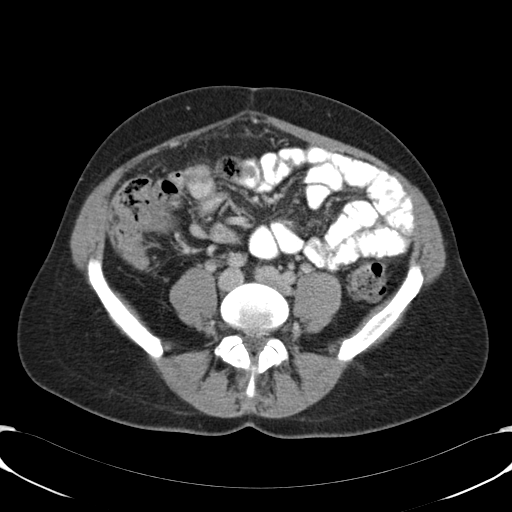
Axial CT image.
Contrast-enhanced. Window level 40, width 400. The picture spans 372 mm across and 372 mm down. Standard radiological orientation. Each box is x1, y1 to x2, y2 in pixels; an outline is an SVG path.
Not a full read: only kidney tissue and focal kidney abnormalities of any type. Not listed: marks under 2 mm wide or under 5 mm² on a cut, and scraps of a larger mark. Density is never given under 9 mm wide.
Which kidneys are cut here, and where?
The slice lies below the level of the kidneys, by less than 3 cm; no kidney tissue is cut.
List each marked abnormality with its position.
None.